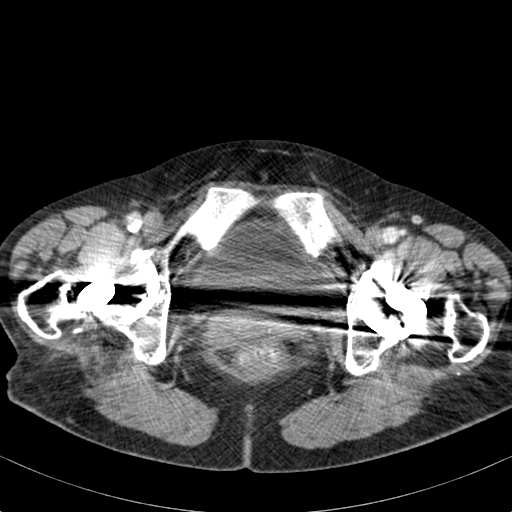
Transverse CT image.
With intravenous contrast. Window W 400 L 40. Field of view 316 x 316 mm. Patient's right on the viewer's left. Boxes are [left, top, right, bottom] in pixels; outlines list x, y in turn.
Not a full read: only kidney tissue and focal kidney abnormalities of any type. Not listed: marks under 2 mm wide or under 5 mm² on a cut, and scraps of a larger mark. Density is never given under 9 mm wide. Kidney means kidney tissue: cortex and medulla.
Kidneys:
This slice is about 18 cm below the level of the kidneys and shows no kidney.